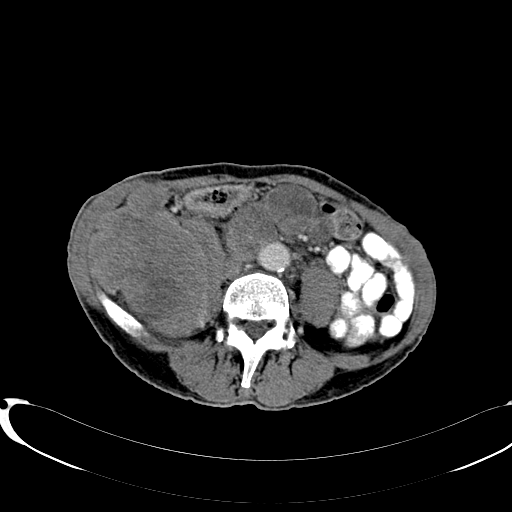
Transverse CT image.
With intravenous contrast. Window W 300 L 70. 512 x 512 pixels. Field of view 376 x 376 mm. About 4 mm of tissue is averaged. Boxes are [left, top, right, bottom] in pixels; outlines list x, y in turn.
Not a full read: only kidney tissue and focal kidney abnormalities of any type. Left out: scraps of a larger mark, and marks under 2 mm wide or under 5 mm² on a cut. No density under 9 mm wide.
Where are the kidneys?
The slice lies below the level of the kidneys, by about 3 cm; no kidney tissue is cut.
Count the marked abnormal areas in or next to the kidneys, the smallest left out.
None.